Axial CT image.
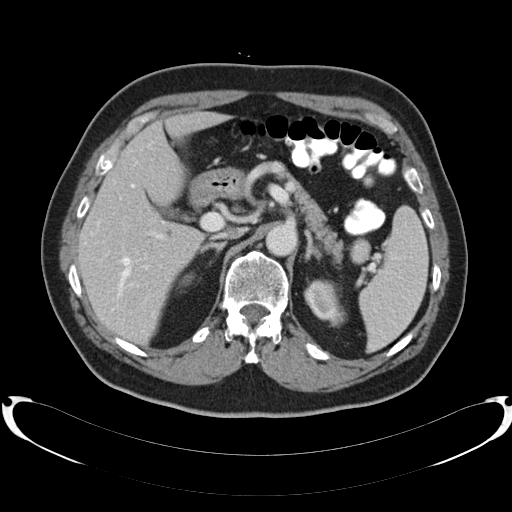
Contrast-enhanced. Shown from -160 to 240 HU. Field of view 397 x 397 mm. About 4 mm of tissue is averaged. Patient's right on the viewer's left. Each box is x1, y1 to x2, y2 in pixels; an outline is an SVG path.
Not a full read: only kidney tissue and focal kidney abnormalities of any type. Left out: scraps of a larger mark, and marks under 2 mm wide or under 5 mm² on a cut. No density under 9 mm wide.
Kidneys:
Only the very edge of the right kidney is cut. Left kidney x1=302 y1=279 x2=346 y2=327; the slice crosses its upper pole.
No focal abnormality is recorded in the left kidney on this cut.